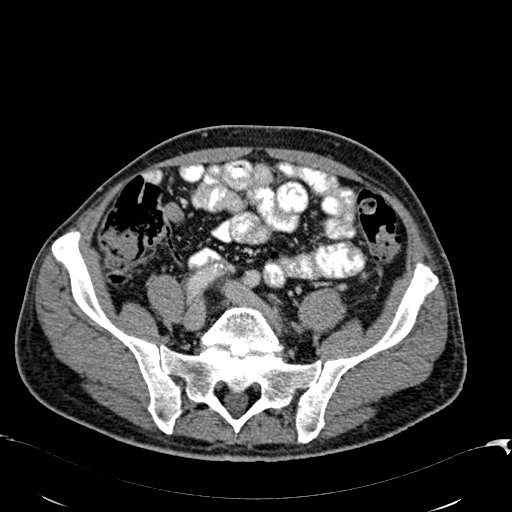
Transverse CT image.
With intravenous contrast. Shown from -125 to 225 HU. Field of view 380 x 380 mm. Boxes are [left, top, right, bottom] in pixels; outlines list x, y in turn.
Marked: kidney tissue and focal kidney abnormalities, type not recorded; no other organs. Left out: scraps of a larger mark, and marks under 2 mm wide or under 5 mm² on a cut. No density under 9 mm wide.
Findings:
No kidney is on this slice, which lies less than 3 cm below the level of the kidneys.